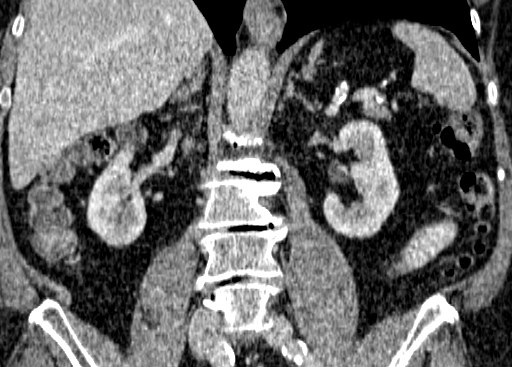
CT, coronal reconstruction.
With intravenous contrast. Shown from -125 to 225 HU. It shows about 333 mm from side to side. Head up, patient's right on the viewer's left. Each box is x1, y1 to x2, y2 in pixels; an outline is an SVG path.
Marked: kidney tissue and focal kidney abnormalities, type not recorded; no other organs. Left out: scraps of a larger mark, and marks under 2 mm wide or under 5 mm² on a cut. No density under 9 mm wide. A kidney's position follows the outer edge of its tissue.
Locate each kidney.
Right kidney x1=86 y1=148 x2=149 y2=249. The left renal parenchyma is at x1=321 y1=120 x2=401 y2=240.
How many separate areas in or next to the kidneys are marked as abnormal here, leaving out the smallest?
None.
No focal abnormality is recorded in either kidney on this cut.